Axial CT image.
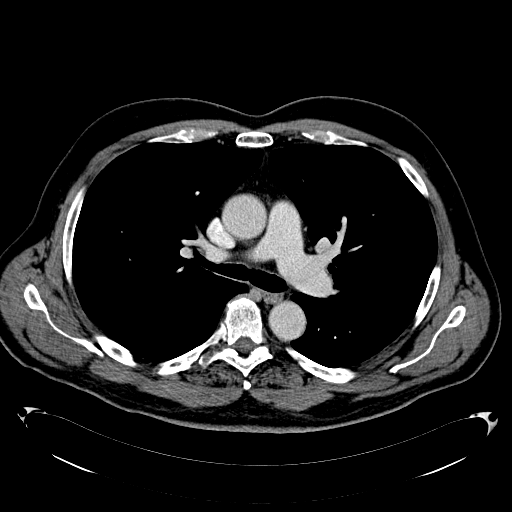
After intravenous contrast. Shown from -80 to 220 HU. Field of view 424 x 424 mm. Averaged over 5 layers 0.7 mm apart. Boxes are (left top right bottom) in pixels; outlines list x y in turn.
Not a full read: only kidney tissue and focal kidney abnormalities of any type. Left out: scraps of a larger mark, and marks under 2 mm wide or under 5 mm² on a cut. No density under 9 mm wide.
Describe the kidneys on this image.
The slice lies above the level of the kidney, by roughly 17 cm; no kidney tissue is cut.